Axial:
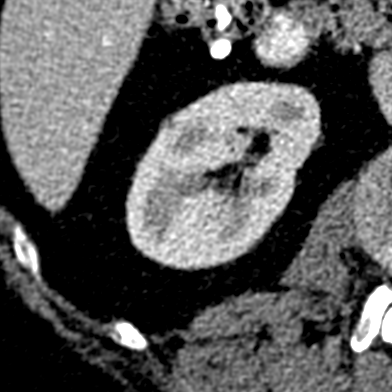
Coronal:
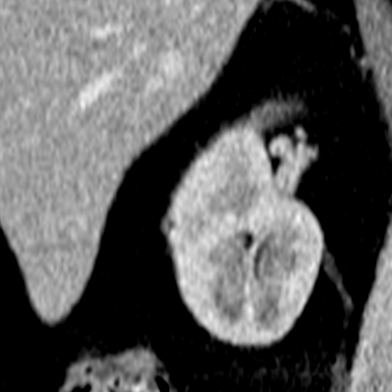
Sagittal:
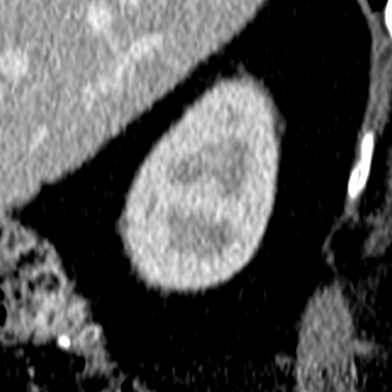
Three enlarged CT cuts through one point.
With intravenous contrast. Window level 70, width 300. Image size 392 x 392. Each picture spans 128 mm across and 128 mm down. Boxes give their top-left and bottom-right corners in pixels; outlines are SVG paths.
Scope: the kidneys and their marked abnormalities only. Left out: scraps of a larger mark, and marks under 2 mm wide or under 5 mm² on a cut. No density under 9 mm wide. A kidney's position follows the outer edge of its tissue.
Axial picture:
Right kidney tissue: x1=123 y1=78 x2=324 y2=272.
| Finding and side | Description | Size on this cut | Attenuation | Position |
|---|---|---|---|---|
| focal abnormality, right kidney | anterolateral part | 0.6 x 0.4 cm | - | x1=159 y1=115 x2=177 y2=131 |
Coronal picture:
Right kidney x1=164 y1=102 x2=326 y2=352.
| Finding and side | Description | Size on this cut | Attenuation | Position |
|---|---|---|---|---|
| focal abnormality, right kidney | lateral part | 0.6 x 0.5 cm | - | x1=159 y1=214 x2=177 y2=236 |
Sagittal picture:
The right renal parenchyma is at x1=119 y1=74 x2=282 y2=294.
| Finding and side | Description | Size on this cut | Attenuation | Position |
|---|---|---|---|---|
| focal abnormality, right kidney | anterior part | 0.6 x 0.4 cm | - | x1=115 y1=214 x2=131 y2=236 |
The focal abnormality at x1=159 y1=115 x2=177 y2=131 (axial), x1=159 y1=214 x2=177 y2=236 (coronal) and x1=115 y1=214 x2=131 y2=236 (sagittal) is one and the same: right kidney, anterolateral part, at the junction of the lower pole and mid portion, 5 mm wide, 4 mm deep and 6 mm tall on these cuts.